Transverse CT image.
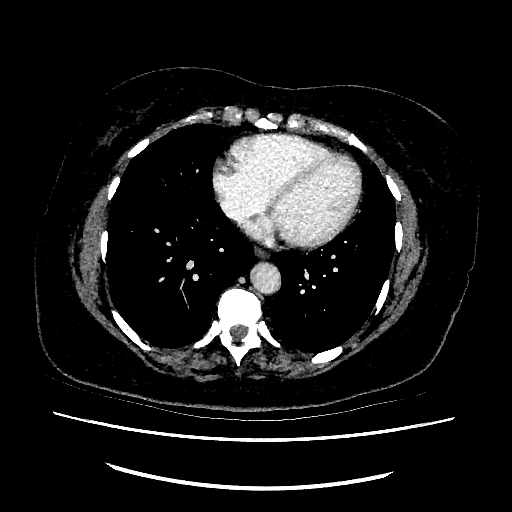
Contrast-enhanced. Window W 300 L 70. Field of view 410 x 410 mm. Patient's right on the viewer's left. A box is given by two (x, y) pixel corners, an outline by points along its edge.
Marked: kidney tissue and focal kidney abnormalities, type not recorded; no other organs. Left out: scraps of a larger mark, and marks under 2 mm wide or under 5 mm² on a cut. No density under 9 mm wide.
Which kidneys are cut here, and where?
No kidney is on this slice, which lies about 8 cm above the level of the kidneys.
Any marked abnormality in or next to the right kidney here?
No.
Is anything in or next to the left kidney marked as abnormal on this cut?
No.